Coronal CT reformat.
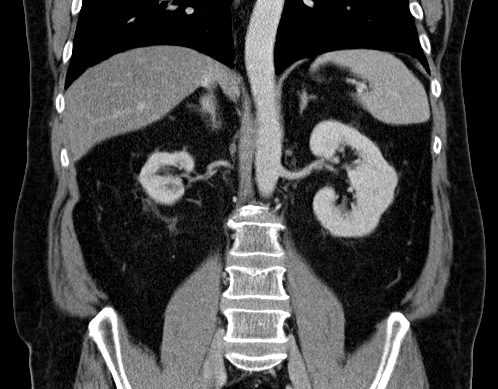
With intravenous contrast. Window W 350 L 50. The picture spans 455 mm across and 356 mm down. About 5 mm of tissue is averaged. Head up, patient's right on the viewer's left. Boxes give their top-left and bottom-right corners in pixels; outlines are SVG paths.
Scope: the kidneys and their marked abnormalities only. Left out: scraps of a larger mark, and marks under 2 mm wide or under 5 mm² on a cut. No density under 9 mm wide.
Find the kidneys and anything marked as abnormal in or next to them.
Right kidney tissue: outline M156 152H184L190 155L194 161V168L188 174H184L185 170L178 165H166L162 166L157 170L156 173L158 175L181 178L183 182L184 194L180 199L175 202L168 204L156 203L147 194L139 180L141 169L147 162L149 157Z. Left kidney tissue: outline M327 120H335L349 125L362 133L376 145L386 161L394 168L396 172L397 184L392 202L388 209L383 213V216L377 228L374 229L370 234L360 237H339L331 235L317 220L313 212L314 195L323 187H332L335 190L337 194L336 202L342 207L349 209L351 207L350 203L355 200V191L350 186L348 171L352 169L354 167V164L359 161V157L356 151L351 146H345L340 148L337 154L329 160L316 157L311 151L309 140L314 127L319 122Z.
No lesion is recorded in either kidney on this cut.